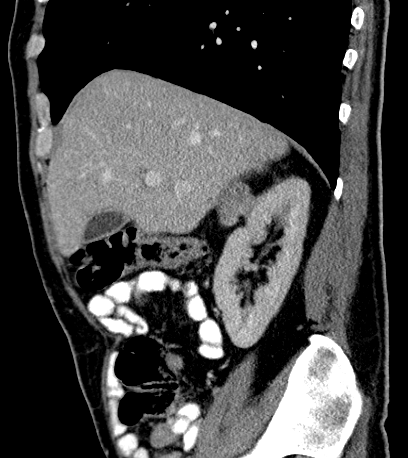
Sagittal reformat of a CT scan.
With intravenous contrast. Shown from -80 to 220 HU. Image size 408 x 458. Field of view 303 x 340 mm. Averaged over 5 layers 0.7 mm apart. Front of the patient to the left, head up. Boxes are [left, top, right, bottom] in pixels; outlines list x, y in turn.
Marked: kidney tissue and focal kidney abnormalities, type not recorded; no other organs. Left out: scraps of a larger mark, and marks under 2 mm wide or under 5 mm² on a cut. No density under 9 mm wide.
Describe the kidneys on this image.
Right kidney tissue: outline [288, 179, 301, 179, 306, 181, 310, 186, 310, 208, 308, 214, 307, 228, 304, 237, 302, 255, 298, 261, 296, 270, 290, 281, 289, 289, 280, 307, 267, 324, 258, 340, 248, 348, 240, 348, 234, 345, 229, 337, 218, 300, 214, 294, 213, 284, 216, 269, 224, 251, 226, 243, 233, 233, 246, 225, 247, 220, 258, 201, 270, 188].
The right kidney shows no marked lesion here.